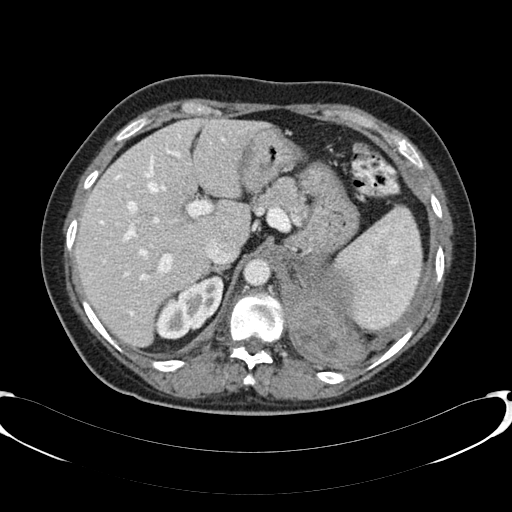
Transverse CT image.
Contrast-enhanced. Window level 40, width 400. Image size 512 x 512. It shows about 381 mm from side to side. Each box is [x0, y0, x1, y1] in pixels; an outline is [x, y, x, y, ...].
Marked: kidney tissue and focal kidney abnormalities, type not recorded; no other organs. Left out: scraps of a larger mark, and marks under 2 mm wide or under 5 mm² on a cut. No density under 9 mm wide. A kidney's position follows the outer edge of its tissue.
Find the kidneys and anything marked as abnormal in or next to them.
The right renal parenchyma is at [155, 276, 225, 341], cut through its upper third. No left kidney on this image.
No lesion is recorded in the right kidney on this cut.